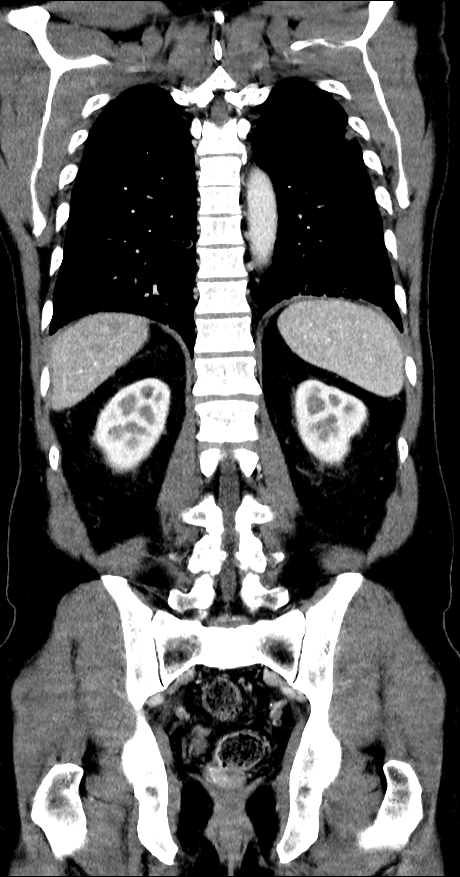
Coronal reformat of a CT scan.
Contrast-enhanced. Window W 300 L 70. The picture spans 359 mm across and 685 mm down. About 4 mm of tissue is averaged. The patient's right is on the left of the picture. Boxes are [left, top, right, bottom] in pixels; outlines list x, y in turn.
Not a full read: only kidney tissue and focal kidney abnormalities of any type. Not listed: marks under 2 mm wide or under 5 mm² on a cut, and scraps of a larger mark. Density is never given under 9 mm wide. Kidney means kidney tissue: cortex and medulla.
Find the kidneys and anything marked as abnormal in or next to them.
Right kidney tissue: outline [151, 377, 161, 380, 168, 386, 169, 389, 169, 406, 164, 429, 149, 455, 134, 469, 127, 472, 115, 471, 109, 465, 104, 453, 96, 445, 94, 441, 94, 435, 99, 416, 105, 406, 119, 390, 129, 384, 134, 383, 137, 380]. Left kidney tissue: outline [307, 379, 317, 379, 322, 383, 335, 386, 338, 389, 345, 391, 348, 394, 359, 399, 365, 406, 367, 411, 367, 417, 361, 430, 351, 439, 350, 450, 343, 460, 339, 463, 323, 462, 315, 457, 305, 446, 297, 429, 295, 415, 295, 395, 300, 384].
No focal abnormality is marked in either kidney on this image.